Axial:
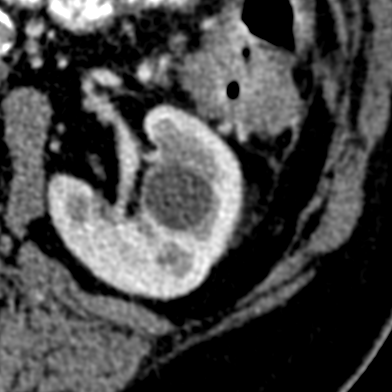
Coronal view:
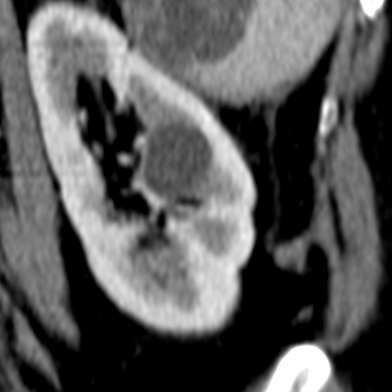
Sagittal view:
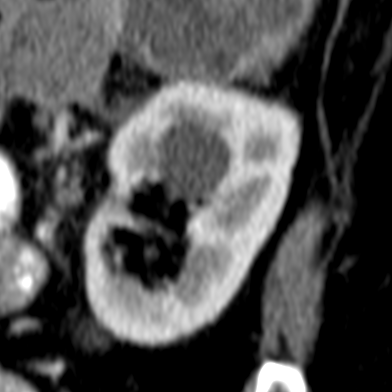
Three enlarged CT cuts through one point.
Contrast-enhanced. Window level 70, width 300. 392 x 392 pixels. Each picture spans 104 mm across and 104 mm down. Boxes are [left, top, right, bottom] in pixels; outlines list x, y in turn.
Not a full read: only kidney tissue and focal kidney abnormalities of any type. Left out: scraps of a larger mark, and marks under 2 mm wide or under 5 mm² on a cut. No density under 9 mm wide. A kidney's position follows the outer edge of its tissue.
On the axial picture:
Left kidney tissue: outline [165, 103, 171, 108, 182, 109, 188, 111, 191, 116, 196, 116, 201, 123, 211, 126, 227, 142, 230, 152, 237, 157, 237, 162, 242, 165, 245, 207, 242, 211, 242, 223, 237, 226, 234, 239, 227, 246, 227, 251, 207, 271, 204, 281, 196, 289, 160, 300, 155, 297, 130, 295, 117, 289, 115, 285, 102, 282, 98, 275, 92, 274, 69, 251, 68, 246, 61, 238, 61, 233, 56, 231, 53, 215, 49, 214, 49, 184, 53, 182, 54, 177, 67, 171, 70, 176, 83, 179, 88, 186, 94, 188, 94, 192, 99, 195, 102, 208, 108, 214, 116, 214, 120, 217, 130, 216, 136, 213, 139, 202, 144, 201, 147, 210, 168, 229, 177, 232, 189, 232, 201, 226, 212, 207, 214, 193, 207, 181, 195, 169, 185, 164, 171, 164, 147, 175, 147, 164, 151, 162, 154, 152, 154, 143, 147, 138, 147, 117, 154, 109, 160, 108]; the slice crosses its mid portion.
- 1.9 x 1.7 cm lesion of the left kidney, at [142, 162, 216, 234]; attenuation near 20 HU, near water density.
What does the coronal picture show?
Left kidney tissue: outline [52, 0, 65, 0, 99, 14, 123, 37, 140, 58, 178, 82, 195, 98, 230, 134, 244, 155, 256, 190, 256, 202, 252, 213, 255, 229, 254, 243, 242, 274, 230, 318, 220, 325, 201, 324, 193, 327, 198, 329, 215, 330, 214, 334, 159, 334, 156, 332, 155, 326, 138, 322, 101, 287, 86, 256, 85, 249, 64, 209, 58, 180, 49, 164, 41, 112, 28, 68, 27, 36, 29, 26, 34, 15].
Lesion of the left kidney, mid portion, 2.2 x 1.9 cm, at [142, 119, 215, 202].
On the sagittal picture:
Left kidney tissue: outline [180, 81, 214, 83, 271, 101, 290, 119, 296, 120, 299, 132, 298, 153, 289, 188, 274, 228, 250, 265, 237, 293, 214, 322, 201, 324, 198, 327, 198, 334, 182, 336, 167, 345, 146, 347, 129, 341, 113, 339, 90, 314, 86, 297, 86, 260, 83, 247, 89, 223, 112, 193, 113, 183, 108, 158, 109, 147, 115, 133, 158, 92, 172, 83].
Lesion of the left kidney, at [75, 320, 109, 352]; seen only at its margin on this cut.
The left kidney has a lesion of 2.2 x 2.0 cm, at [157, 118, 232, 201].
The lesion at [142, 162, 216, 234] (axial), [142, 119, 215, 202] (coronal) and [157, 118, 232, 201] (sagittal) is one and the same: left kidney, mid portion, transverse 19 mm, AP 19 mm, craniocaudal 21 mm.